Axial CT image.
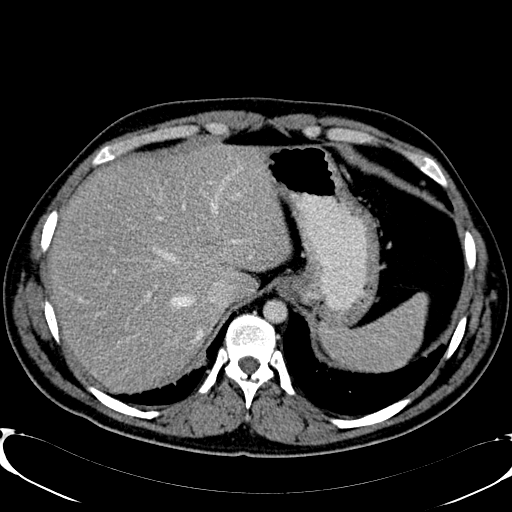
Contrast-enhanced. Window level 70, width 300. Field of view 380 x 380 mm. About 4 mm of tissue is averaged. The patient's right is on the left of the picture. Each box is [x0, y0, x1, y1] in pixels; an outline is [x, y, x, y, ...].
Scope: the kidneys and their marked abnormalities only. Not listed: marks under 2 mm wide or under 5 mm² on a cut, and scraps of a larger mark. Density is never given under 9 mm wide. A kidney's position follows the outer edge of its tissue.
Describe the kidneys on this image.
No kidney is on this slice, which lies roughly 3 cm above the level of the kidneys.